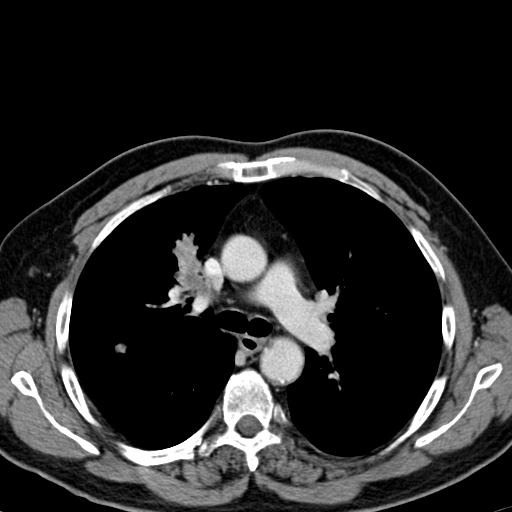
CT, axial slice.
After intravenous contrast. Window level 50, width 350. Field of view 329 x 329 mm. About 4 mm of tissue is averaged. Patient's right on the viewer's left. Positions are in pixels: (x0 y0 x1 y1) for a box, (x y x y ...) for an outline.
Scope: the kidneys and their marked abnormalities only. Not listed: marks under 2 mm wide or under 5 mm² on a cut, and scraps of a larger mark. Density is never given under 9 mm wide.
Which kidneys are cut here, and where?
The slice lies above the level of the kidneys, by roughly 14 cm; no kidney tissue is cut.
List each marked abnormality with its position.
None.